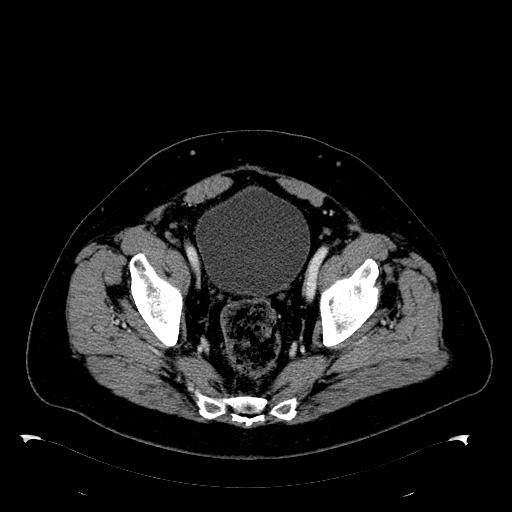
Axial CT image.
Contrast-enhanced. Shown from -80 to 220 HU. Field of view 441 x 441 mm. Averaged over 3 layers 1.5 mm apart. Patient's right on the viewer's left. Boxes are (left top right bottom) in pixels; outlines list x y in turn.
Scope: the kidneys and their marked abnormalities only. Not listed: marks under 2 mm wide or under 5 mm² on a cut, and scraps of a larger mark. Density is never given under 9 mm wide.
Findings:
This slice is roughly 14 cm below the level of the kidneys and shows no kidney.